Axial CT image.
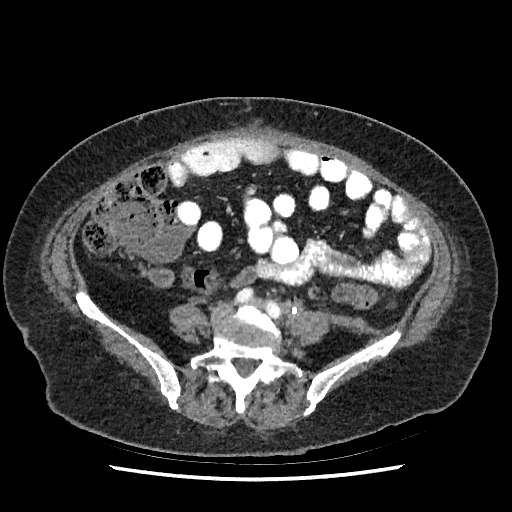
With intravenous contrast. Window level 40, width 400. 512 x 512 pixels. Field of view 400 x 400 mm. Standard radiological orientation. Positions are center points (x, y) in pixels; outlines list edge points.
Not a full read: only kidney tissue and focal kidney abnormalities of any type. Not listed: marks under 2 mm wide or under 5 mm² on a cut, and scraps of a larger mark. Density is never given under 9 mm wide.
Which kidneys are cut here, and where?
No kidney is on this slice, which lies about 3 cm below the level of the kidneys.
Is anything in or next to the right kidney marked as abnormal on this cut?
No.
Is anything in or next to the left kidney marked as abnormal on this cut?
No.